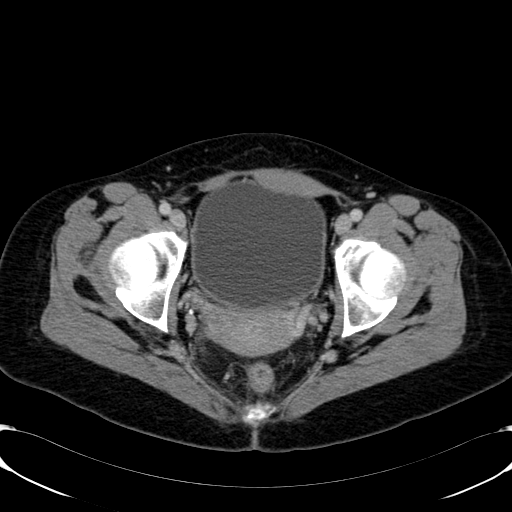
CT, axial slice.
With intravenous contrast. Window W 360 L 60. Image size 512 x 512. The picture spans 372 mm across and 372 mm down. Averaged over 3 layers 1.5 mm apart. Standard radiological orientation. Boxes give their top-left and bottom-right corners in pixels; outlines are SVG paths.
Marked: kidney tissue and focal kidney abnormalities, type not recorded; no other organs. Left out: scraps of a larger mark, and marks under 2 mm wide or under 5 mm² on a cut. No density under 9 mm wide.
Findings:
This slice is roughly 14 cm below the level of the kidneys and shows no kidney.